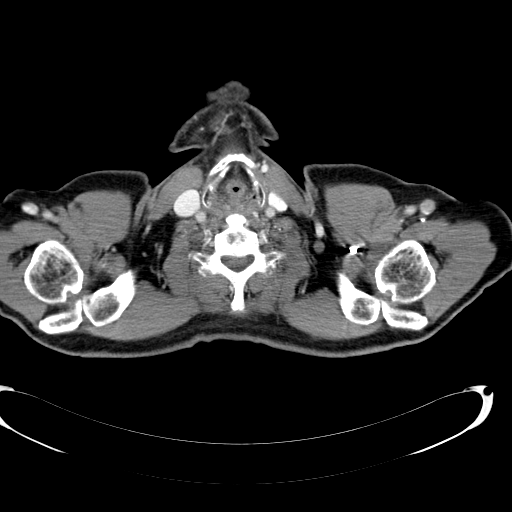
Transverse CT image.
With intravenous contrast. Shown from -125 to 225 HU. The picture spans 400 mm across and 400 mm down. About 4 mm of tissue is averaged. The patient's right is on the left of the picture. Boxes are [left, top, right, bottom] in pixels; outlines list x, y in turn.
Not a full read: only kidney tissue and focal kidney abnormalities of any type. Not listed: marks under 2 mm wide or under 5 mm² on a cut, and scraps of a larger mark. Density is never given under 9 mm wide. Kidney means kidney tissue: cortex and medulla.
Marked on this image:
The slice lies above the level of the kidney, by roughly 32 cm; no kidney tissue is cut.